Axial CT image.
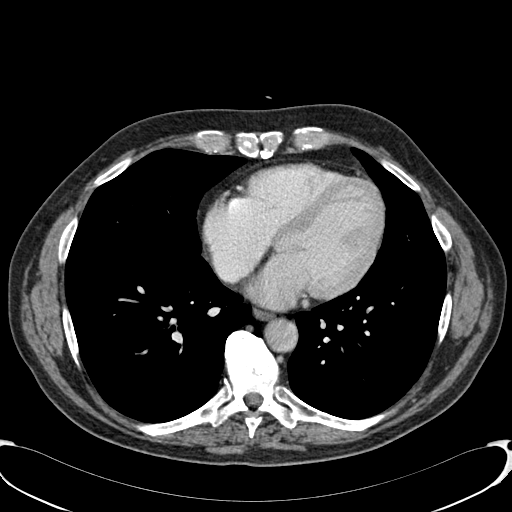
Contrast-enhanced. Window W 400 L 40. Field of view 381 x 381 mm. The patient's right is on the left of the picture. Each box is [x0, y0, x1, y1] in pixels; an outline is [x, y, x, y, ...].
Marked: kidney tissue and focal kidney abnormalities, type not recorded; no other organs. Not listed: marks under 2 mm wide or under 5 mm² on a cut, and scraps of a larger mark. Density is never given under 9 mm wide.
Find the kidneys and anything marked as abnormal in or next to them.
This slice is roughly 12 cm above the level of the kidneys and shows no kidney.